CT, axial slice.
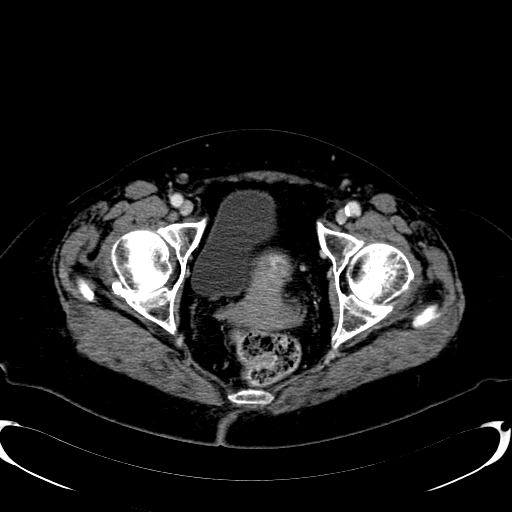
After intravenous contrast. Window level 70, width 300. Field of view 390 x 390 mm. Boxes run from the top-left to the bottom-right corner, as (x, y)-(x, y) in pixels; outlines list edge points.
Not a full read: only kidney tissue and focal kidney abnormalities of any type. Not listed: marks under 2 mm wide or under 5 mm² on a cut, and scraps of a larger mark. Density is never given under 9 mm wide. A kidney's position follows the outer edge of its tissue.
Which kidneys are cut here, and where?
No kidney is on this slice, which lies roughly 16 cm below the level of the kidney.
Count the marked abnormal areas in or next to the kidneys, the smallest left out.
None.